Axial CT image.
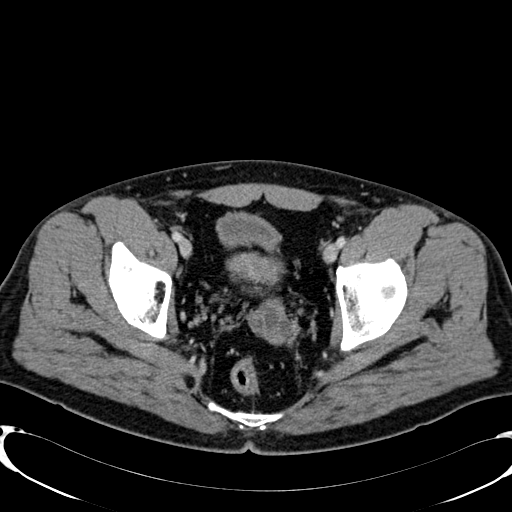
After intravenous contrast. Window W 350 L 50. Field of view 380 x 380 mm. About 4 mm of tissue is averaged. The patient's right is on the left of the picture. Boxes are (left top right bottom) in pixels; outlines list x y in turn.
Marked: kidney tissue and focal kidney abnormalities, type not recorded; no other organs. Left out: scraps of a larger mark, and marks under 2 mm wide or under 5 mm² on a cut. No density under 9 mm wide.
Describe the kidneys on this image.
This slice is about 19 cm below the level of the kidneys and shows no kidney.